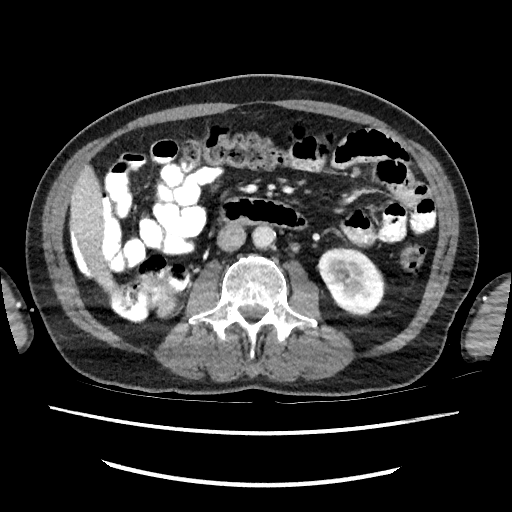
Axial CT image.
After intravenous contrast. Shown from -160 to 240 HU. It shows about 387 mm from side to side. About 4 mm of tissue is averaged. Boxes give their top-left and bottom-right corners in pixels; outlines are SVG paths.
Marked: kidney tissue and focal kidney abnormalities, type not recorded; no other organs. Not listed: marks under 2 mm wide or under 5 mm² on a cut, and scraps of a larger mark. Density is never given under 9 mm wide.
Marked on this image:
The right kidney is not seen on this cut. Left kidney x1=316 y1=245 x2=386 y2=316, cut through its lower pole.
No lesion is recorded in the left kidney on this cut.